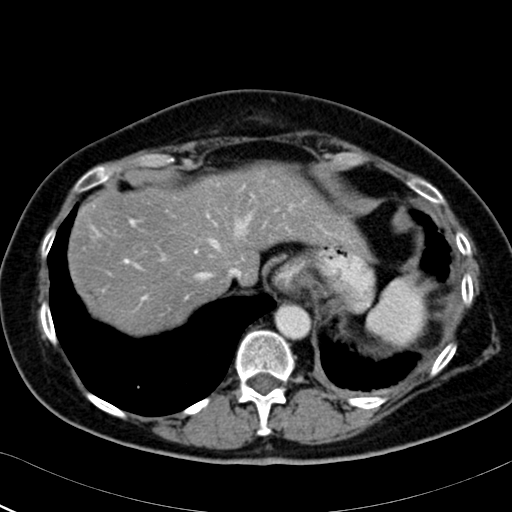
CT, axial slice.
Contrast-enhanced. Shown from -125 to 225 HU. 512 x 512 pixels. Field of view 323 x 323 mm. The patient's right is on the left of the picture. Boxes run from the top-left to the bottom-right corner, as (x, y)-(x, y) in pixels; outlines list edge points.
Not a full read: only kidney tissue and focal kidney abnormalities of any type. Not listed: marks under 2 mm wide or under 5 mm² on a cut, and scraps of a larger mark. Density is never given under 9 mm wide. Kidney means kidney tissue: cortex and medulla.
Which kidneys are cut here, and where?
No kidney is on this slice, which lies roughly 4 cm above the level of the kidneys.
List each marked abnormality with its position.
None.